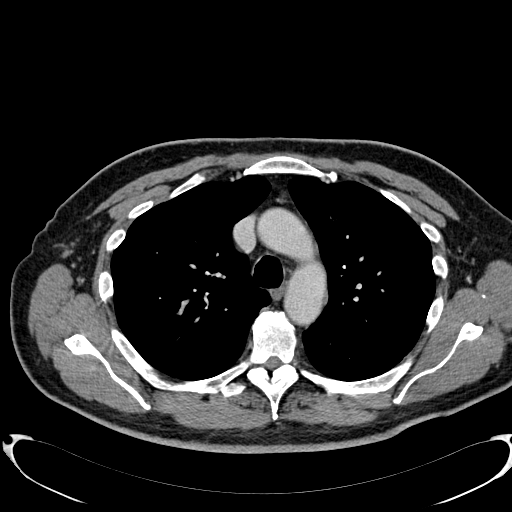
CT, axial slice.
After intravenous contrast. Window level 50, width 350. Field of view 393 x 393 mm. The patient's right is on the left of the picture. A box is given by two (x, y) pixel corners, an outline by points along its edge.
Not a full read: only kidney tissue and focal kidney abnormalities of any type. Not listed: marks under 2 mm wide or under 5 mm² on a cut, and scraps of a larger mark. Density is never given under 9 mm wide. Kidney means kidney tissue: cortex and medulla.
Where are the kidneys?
This slice is about 21 cm above the level of the kidneys and shows no kidney.
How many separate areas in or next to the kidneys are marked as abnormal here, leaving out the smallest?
None.